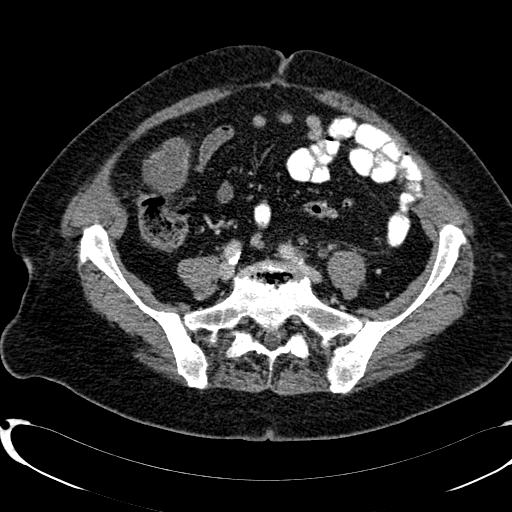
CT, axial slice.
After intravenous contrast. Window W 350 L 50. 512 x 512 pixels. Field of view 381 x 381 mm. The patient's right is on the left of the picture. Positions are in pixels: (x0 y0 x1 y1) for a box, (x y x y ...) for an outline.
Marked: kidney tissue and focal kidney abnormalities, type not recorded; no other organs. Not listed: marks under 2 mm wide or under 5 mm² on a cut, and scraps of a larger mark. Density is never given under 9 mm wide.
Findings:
This slice is roughly 4 cm below the level of the kidneys and shows no kidney.